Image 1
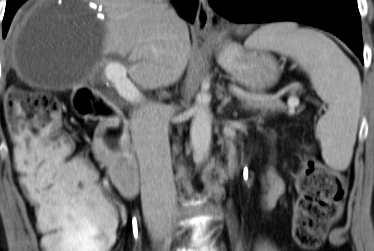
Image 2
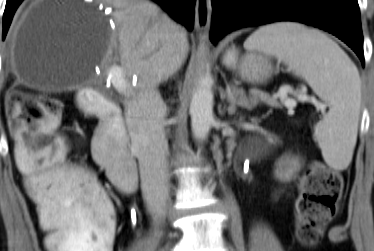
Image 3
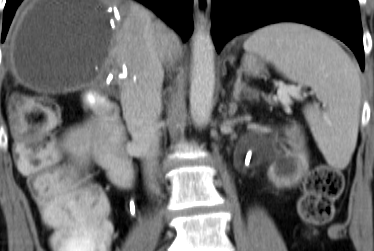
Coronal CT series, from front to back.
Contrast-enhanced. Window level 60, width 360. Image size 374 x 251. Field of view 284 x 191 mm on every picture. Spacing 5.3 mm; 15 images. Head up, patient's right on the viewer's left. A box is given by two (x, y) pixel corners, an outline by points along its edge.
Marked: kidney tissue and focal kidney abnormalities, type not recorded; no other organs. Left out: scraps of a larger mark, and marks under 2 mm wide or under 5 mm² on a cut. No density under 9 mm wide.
The left kidney comes into view on image 2. Right kidney: first seen on image 3. On image 2, left kidney (274, 152)-(303, 184). Images 1 to 3: no lesion recorded.
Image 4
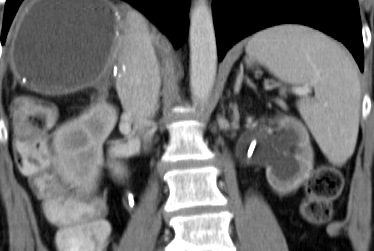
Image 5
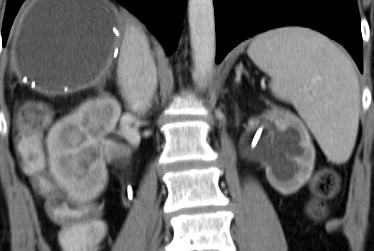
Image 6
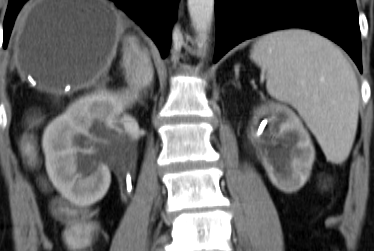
On image 4, right kidney (50, 102)-(118, 194) and left kidney (264, 115)-(316, 197). No lesion is marked on images 4 to 6.
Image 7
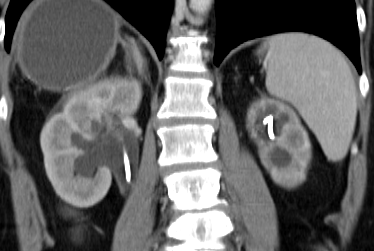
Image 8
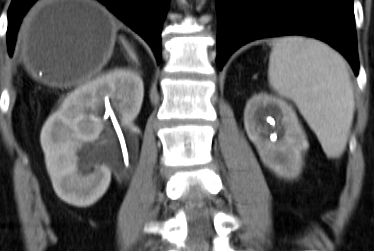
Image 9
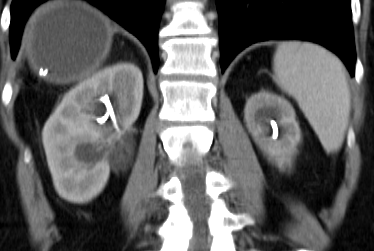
On image 7, right kidney (38, 77)-(143, 209) and left kidney (245, 97)-(313, 191). Images 7 to 9: no lesion recorded.
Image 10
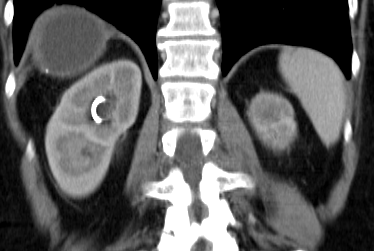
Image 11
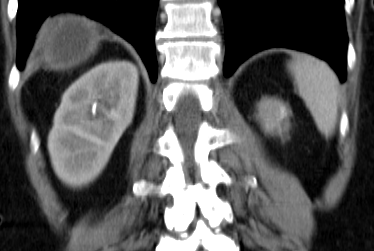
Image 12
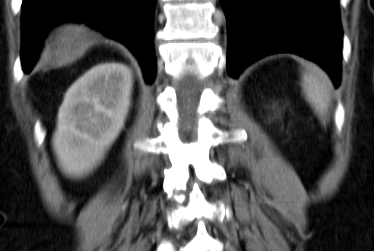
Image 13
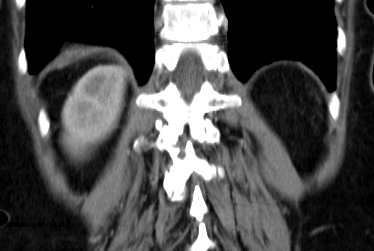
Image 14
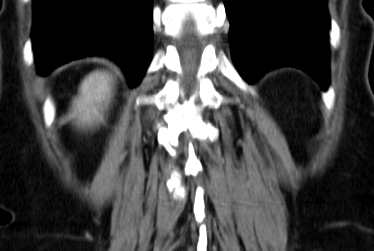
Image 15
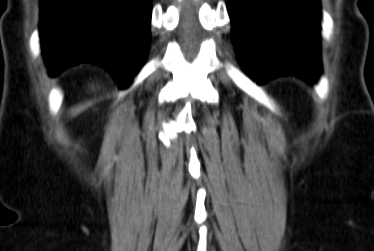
On image 14, right kidney (69, 70)-(115, 134). No lesion is marked on images 10 to 15. Left kidney: last seen on image 11. The right kidney ends on image 14.
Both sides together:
Right kidney: about 12 cm long, about 190 mL of kidney tissue, no marked lesions.
Left kidney: about 8.5 cm long, about 60 mL of kidney tissue, no marked lesions.